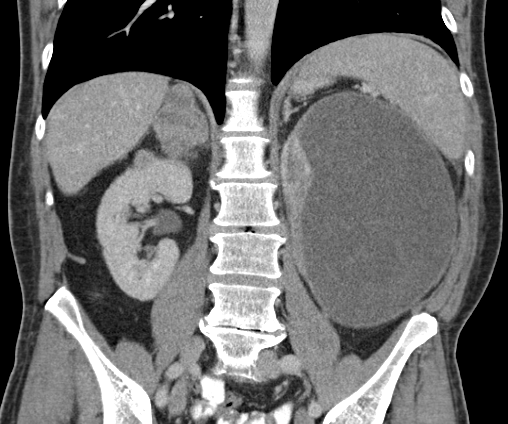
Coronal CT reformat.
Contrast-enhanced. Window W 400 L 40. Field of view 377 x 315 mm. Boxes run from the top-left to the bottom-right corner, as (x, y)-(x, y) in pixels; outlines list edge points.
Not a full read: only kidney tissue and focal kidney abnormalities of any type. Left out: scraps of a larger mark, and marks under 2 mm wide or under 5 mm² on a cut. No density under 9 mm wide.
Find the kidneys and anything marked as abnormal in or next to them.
Right kidney tissue: outline (151, 162) (157, 162) (160, 164) (178, 165) (185, 168) (191, 177) (193, 190) (189, 199) (185, 202) (174, 201) (166, 197) (163, 192) (158, 191) (154, 193) (148, 201) (137, 204) (127, 210) (126, 215) (134, 227) (136, 244) (142, 250) (136, 254) (136, 256) (139, 260) (143, 261) (149, 258) (152, 255) (156, 243) (160, 240) (173, 240) (178, 248) (178, 260) (171, 274) (155, 297) (149, 300) (140, 300) (127, 294) (117, 284) (104, 259) (103, 248) (97, 236) (98, 209) (106, 190) (126, 171) (136, 168) (144, 163). Left kidney tissue: outline (294, 128) (297, 128) (297, 137) (300, 149) (310, 165) (309, 198) (300, 209) (300, 219) (305, 249) (302, 260) (302, 263) (305, 268) (305, 279) (300, 275) (296, 257) (288, 234) (288, 214) (284, 204) (282, 181) (280, 175) (282, 155) (288, 137).
- Focal lesion of the left kidney, 175 x 120 mm, outline (333, 94) (366, 94) (391, 104) (400, 113) (412, 120) (420, 128) (434, 148) (451, 182) (454, 194) (454, 242) (448, 263) (442, 276) (431, 291) (423, 297) (422, 301) (419, 304) (396, 319) (386, 324) (375, 327) (348, 326) (331, 320) (325, 315) (319, 301) (310, 290) (311, 286) (305, 281) (305, 270) (302, 264) (305, 248) (300, 221) (300, 207) (309, 197) (310, 167) (299, 148) (297, 139) (297, 127) (299, 122) (313, 104) (318, 100) (324, 99); about 10 HU inside, near water density, hypodense to the adjacent parenchyma (65 HU).
No focal lesion is recorded in the right kidney on this cut.